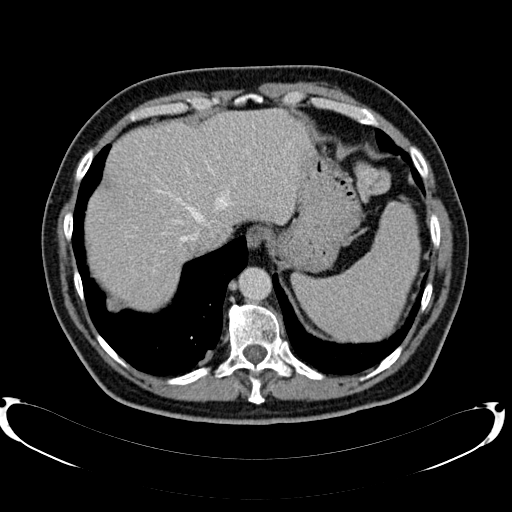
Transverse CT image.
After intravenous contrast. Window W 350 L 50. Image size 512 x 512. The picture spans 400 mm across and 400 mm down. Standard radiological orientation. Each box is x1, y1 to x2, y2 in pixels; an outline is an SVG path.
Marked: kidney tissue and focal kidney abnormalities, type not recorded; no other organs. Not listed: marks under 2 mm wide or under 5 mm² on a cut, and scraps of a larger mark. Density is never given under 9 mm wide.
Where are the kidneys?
The slice lies above the level of the kidneys, by about 3 cm; no kidney tissue is cut.
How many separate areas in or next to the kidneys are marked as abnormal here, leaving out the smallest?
None.